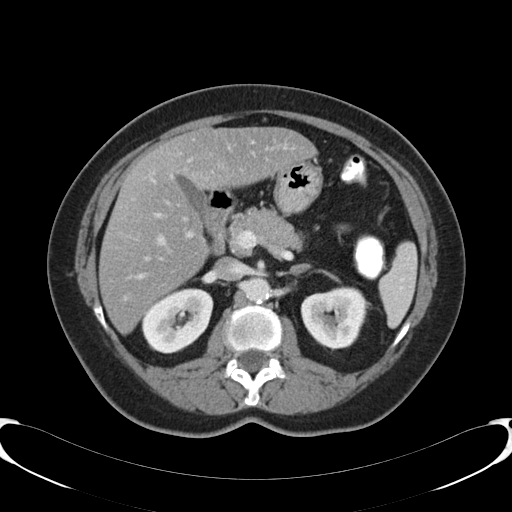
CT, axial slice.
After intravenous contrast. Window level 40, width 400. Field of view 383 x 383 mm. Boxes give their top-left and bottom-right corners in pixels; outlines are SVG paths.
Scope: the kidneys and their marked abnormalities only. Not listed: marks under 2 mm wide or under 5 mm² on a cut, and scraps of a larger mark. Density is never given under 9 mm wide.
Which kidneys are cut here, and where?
Right kidney tissue: x1=140 y1=287 x2=215 y2=355; the slice crosses its upper pole. Left kidney tissue: x1=299 y1=286 x2=368 y2=350; the slice crosses its upper pole.
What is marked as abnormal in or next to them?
No focal abnormality is marked in either kidney on this image.